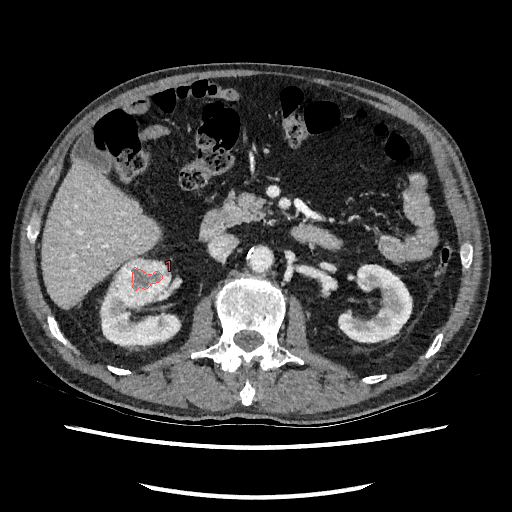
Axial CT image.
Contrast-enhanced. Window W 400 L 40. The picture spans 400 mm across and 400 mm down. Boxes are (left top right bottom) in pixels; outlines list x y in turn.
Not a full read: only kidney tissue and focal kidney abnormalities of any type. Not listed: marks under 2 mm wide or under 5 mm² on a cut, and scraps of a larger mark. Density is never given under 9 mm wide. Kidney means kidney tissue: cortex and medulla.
Right kidney (99 258 182 349), cut through its interpolar region. The left renal parenchyma is at (336 263 414 345), cut through its interpolar region.
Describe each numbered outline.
1. Lesion of the right kidney, anterior part, 23 x 17 mm, about 40 HU inside, hypodense to the adjacent parenchyma (150 HU).